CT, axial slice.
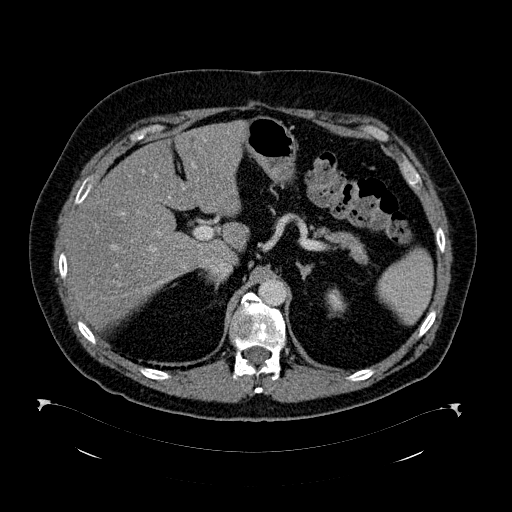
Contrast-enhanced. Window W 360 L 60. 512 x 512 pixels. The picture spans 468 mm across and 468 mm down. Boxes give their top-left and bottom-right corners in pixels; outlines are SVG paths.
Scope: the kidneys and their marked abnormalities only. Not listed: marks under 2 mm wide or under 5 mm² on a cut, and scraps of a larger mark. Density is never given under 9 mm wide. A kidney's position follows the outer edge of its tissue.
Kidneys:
No right kidney on this image. Left kidney tissue: outline M334 289H338L342 294L346 306V309L343 312L332 309L328 304V291Z, cut through its upper third.
No focal abnormality is recorded in the left kidney on this cut.